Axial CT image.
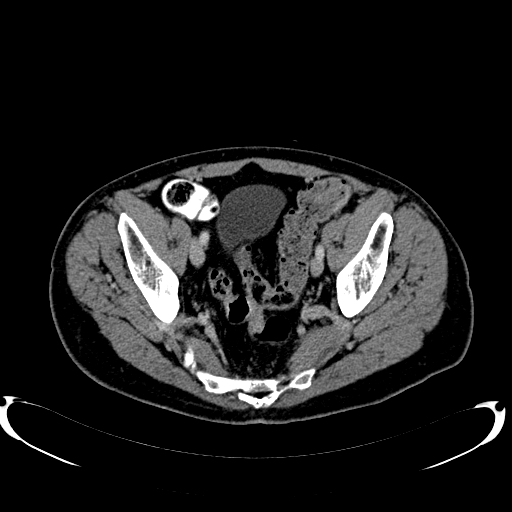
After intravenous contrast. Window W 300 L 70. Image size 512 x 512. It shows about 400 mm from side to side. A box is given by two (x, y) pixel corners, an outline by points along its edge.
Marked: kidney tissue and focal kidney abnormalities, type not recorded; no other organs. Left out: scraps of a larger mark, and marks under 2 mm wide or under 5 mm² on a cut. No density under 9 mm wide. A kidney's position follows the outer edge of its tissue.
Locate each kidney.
This slice is about 12 cm below the level of the kidneys and shows no kidney.
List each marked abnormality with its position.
None.